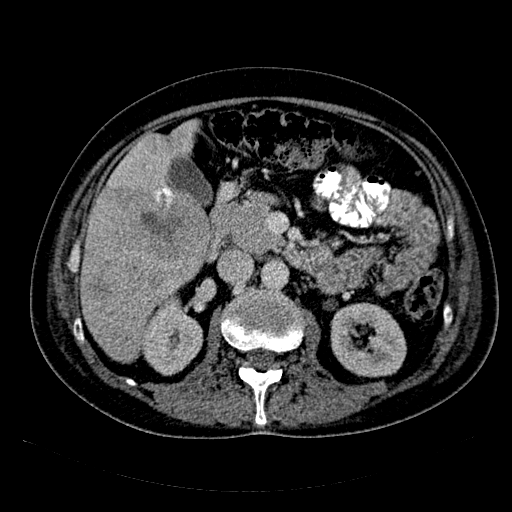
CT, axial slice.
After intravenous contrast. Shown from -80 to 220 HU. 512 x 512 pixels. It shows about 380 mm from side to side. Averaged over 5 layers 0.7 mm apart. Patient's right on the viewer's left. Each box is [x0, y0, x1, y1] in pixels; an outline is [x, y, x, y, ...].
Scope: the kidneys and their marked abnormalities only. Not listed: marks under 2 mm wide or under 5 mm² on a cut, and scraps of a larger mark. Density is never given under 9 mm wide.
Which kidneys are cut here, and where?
The right renal parenchyma is at [143, 297, 205, 377]; the slice crosses its upper pole. Left kidney [329, 301, 408, 378].
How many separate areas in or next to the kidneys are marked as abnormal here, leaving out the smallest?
None.
No focal abnormality is recorded in either kidney on this cut.